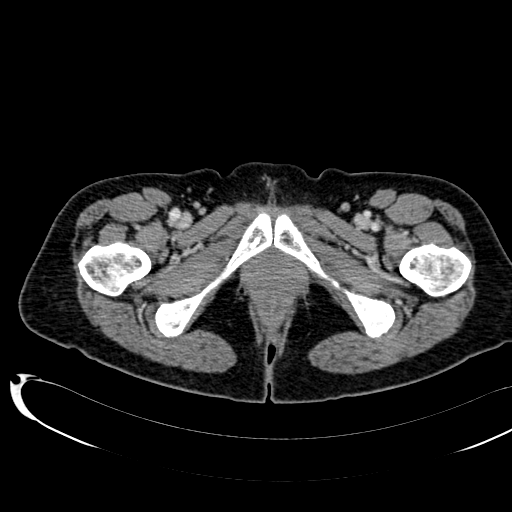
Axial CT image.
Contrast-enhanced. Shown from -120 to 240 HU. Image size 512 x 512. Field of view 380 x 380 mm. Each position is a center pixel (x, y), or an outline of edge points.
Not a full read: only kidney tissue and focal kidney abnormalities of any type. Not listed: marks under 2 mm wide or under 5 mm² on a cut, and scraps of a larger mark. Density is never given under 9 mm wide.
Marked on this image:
No kidney is on this slice, which lies about 21 cm below the level of the kidneys.